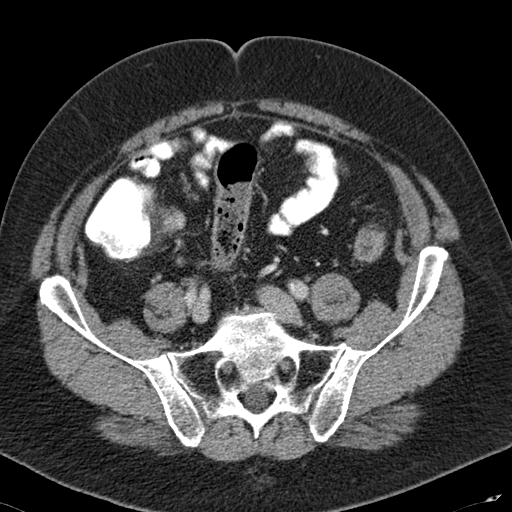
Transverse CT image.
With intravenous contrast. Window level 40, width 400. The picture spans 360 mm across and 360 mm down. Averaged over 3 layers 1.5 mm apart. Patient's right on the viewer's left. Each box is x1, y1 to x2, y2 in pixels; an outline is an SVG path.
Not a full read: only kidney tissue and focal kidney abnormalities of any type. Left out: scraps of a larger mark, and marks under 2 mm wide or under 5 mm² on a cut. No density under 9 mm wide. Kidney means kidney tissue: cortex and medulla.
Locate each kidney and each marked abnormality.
No kidney is on this slice, which lies about 8 cm below the level of the kidneys.